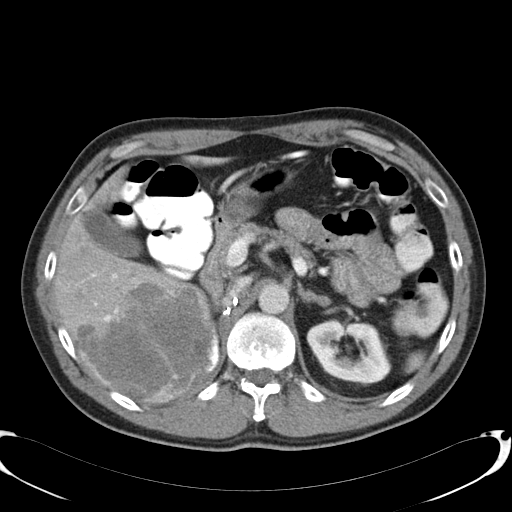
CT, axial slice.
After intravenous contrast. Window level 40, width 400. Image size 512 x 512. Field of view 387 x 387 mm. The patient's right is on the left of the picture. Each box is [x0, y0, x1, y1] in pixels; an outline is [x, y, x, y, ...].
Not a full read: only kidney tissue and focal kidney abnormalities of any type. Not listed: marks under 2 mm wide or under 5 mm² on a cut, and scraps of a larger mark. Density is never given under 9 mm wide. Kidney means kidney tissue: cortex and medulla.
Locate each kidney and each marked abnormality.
The right kidney is absent. Left kidney tissue: [305, 319, 392, 386].